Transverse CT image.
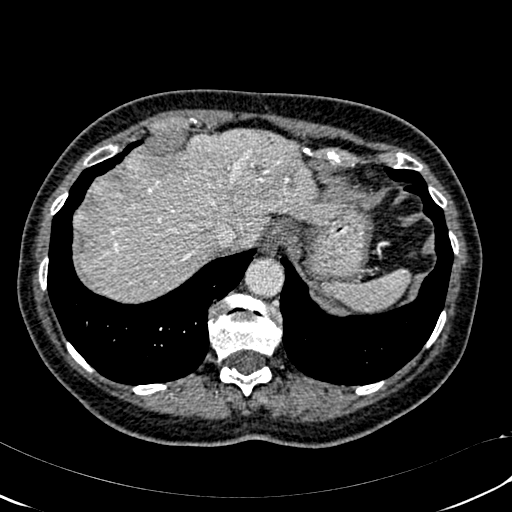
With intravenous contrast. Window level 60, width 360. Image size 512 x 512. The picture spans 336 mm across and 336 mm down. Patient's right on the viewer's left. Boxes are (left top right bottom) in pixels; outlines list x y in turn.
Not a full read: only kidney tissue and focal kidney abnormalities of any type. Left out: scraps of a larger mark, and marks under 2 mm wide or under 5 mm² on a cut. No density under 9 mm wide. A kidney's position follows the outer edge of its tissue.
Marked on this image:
No kidney is on this slice, which lies roughly 3 cm above the level of the kidneys.